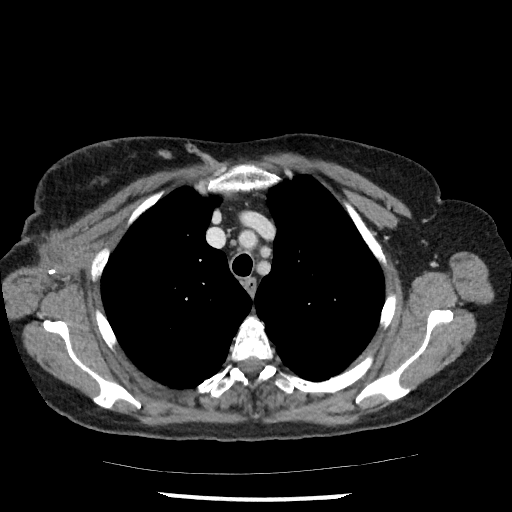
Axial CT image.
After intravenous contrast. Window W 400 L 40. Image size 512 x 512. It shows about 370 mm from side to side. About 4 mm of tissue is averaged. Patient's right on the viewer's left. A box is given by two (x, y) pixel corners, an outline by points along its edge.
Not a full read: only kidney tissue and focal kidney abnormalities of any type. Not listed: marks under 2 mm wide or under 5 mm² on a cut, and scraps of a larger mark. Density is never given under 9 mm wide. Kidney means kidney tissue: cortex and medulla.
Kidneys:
This slice is roughly 22 cm above the level of the kidneys and shows no kidney.